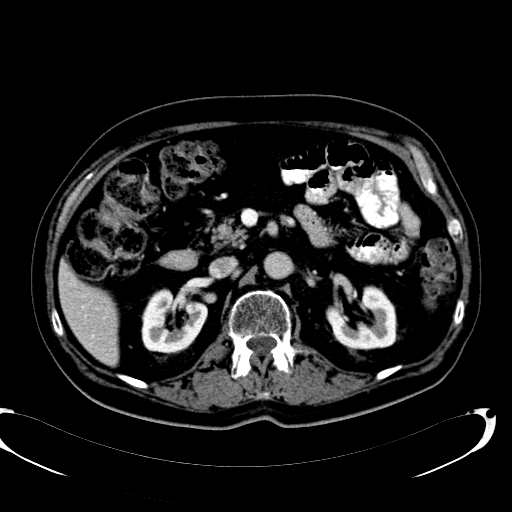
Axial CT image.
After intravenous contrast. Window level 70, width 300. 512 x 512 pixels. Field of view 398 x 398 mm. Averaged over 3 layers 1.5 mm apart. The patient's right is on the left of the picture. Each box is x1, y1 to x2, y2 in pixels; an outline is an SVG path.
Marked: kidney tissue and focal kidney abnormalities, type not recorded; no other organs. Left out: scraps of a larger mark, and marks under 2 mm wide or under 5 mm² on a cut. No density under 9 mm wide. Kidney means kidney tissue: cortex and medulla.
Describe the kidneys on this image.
The right renal parenchyma is at x1=140 y1=288 x2=210 y2=355. The left renal parenchyma is at x1=325 y1=284 x2=399 y2=351.
No focal abnormality is marked in either kidney on this image.